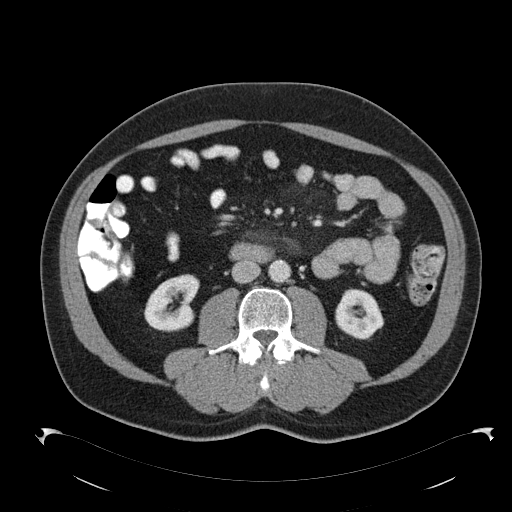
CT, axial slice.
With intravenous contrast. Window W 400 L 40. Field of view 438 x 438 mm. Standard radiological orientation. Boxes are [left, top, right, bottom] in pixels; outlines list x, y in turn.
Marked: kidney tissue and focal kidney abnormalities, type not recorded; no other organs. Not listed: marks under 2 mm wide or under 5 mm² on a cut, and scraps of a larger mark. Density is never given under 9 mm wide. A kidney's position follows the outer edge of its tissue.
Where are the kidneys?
The right renal parenchyma is at [142, 273, 202, 332]. Left kidney tissue: [334, 288, 385, 340], at the level of its lower pole.
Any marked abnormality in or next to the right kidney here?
No. No focal lesion is recorded in the right kidney on this cut.
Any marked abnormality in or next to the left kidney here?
No. The left kidney shows no marked focal lesion here.